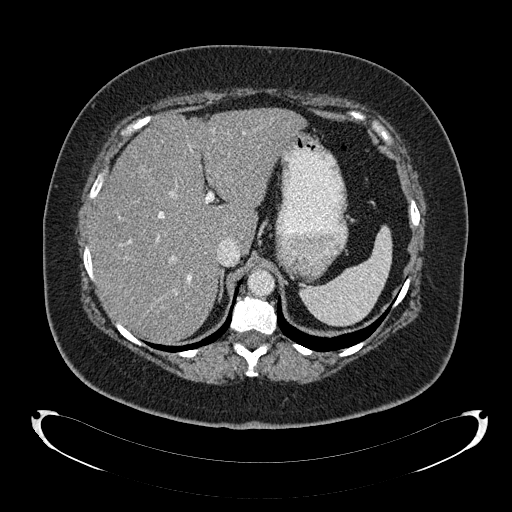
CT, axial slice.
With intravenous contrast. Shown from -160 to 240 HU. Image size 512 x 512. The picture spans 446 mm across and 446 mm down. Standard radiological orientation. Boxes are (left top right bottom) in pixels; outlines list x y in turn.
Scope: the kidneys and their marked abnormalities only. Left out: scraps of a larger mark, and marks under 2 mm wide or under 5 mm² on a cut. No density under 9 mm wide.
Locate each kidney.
The slice lies above the level of the kidneys, by roughly 3 cm; no kidney tissue is cut.
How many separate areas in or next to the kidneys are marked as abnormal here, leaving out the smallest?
None.